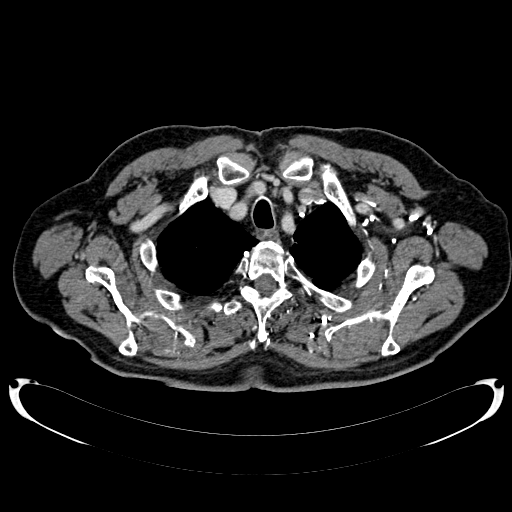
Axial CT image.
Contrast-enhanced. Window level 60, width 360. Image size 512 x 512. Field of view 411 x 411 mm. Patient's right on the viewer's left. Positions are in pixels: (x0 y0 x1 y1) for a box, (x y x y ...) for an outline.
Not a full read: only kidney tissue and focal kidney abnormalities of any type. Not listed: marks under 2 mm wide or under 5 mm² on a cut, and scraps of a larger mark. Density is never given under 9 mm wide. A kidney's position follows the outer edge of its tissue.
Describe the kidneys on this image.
This slice is roughly 24 cm above the level of the kidneys and shows no kidney.